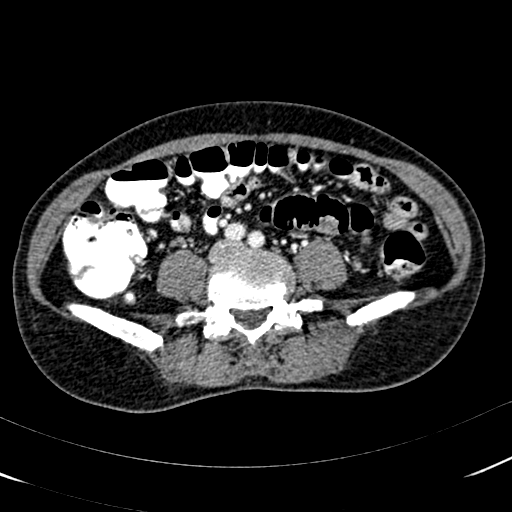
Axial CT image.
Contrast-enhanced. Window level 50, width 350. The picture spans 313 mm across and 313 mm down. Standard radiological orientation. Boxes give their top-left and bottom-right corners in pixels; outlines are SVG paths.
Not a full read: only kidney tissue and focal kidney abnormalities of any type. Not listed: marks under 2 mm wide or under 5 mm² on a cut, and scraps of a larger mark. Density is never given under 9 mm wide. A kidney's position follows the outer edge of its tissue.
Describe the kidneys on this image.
No kidney is on this slice, which lies about 4 cm below the level of the kidneys.